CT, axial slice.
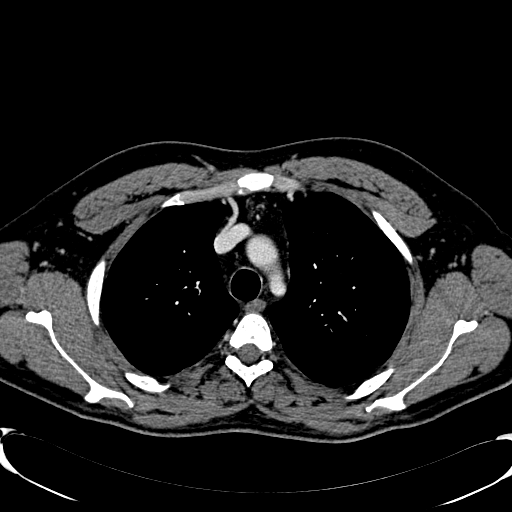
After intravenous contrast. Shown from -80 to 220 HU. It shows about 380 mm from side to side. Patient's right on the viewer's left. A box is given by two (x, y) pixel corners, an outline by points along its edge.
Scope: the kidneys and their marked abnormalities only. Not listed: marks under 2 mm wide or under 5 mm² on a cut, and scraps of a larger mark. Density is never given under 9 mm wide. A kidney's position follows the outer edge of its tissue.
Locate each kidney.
This slice is about 19 cm above the level of the kidneys and shows no kidney.
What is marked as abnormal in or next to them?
None.